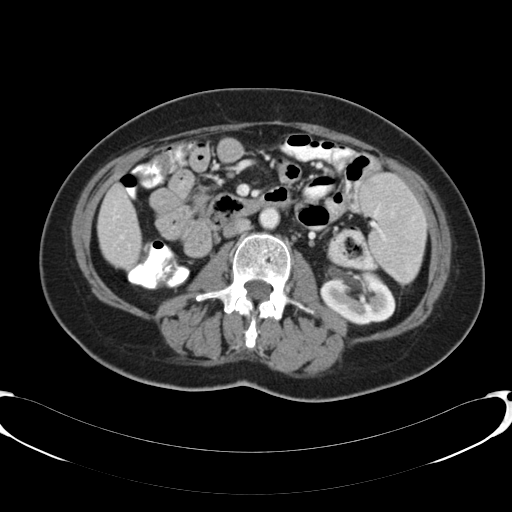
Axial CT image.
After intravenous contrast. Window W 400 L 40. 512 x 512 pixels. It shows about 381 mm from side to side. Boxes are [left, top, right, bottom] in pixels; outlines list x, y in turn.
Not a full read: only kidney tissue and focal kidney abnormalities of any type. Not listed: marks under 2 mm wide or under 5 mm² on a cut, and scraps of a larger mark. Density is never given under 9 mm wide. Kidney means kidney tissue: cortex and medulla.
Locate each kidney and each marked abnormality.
No right kidney on this image. Left kidney tissue: [319, 271, 397, 327].
No focal abnormality is marked in the left kidney on this image.